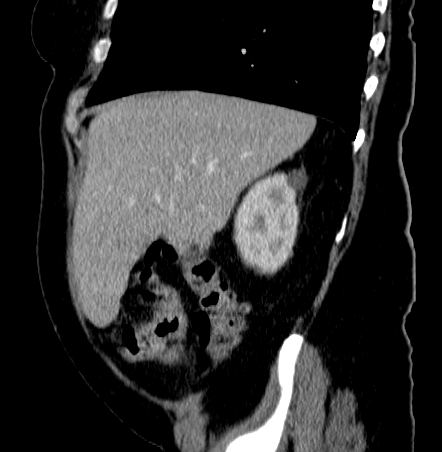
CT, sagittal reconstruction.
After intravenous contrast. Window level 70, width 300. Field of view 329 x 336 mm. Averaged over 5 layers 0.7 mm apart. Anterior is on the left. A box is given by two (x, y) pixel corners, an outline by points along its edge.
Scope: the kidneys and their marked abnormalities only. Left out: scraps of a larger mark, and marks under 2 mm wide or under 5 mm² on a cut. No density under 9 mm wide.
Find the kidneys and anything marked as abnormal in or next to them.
Right kidney tissue: outline (272, 174) (286, 174) (286, 180) (288, 184) (295, 189) (296, 204) (299, 210) (299, 223) (296, 234) (296, 240) (292, 248) (291, 255) (284, 264) (275, 272) (262, 274) (254, 268) (245, 264) (237, 251) (237, 246) (235, 243) (235, 218) (242, 201) (252, 186) (256, 182).
Focal lesion of the right kidney, posterior upper pole, 16 x 16 mm, outline (292, 170) (304, 170) (305, 171) (304, 174) (306, 175) (306, 180) (304, 183) (305, 187) (302, 189) (296, 190) (288, 186) (286, 180) (287, 178) (286, 174) (289, 173); attenuation near 30 HU, lower than the kidney tissue beside it (about 120 HU).